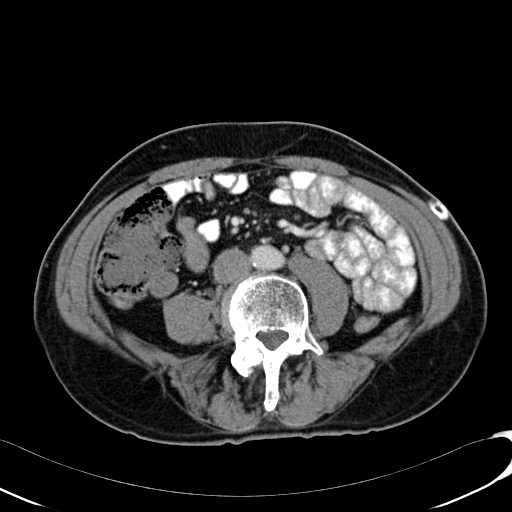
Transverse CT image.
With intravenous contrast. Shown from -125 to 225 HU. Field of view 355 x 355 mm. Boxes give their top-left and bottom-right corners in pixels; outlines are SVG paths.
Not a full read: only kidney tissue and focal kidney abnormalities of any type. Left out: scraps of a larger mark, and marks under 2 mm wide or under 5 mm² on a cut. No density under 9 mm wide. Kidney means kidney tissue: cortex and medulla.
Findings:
No kidney is on this slice, which lies less than 3 cm below the level of the kidneys.